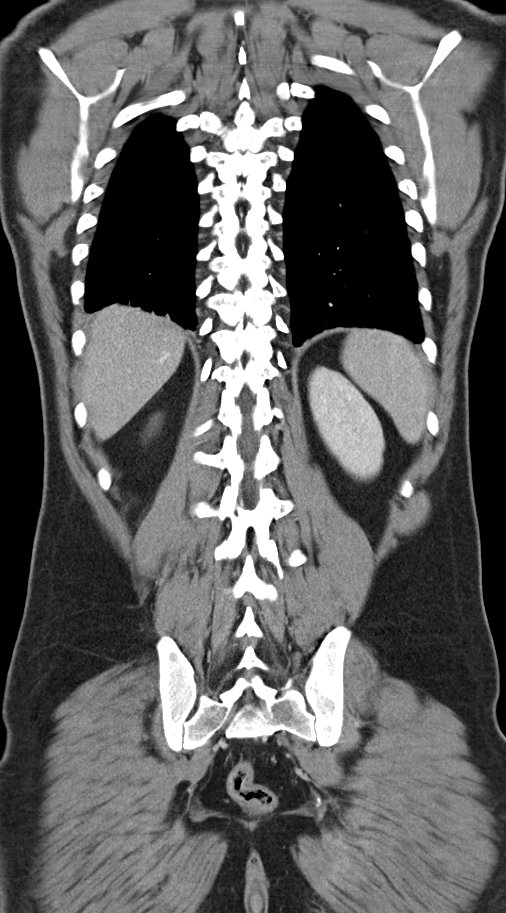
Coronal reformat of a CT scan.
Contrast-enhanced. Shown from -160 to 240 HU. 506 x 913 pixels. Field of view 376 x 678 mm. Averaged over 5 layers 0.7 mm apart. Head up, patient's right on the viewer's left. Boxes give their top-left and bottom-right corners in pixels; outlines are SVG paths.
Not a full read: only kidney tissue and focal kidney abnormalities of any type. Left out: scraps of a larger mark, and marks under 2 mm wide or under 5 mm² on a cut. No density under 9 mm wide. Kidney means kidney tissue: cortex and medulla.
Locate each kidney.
The right kidney is not seen on this cut. Left kidney tissue: x1=308 y1=366 x2=386 y2=480.
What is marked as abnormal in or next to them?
The left kidney shows no marked lesion here.